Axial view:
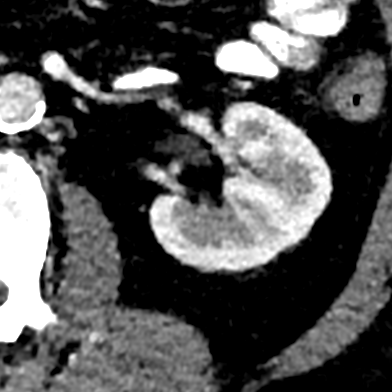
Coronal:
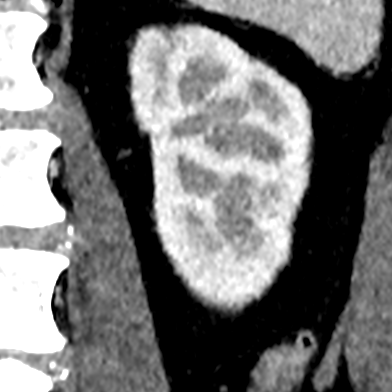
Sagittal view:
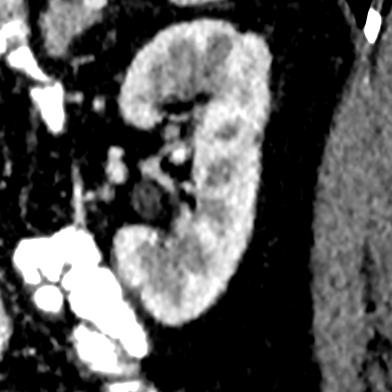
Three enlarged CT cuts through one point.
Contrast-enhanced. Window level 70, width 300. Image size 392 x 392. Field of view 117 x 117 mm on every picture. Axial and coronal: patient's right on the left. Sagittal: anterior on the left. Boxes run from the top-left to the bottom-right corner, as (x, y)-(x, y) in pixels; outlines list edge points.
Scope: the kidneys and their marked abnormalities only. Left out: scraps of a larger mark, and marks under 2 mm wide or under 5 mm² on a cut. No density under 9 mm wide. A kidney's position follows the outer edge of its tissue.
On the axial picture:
The left renal parenchyma is at (145, 98)-(337, 276); the slice crosses its middle third.
No focal abnormality is marked in the left kidney on this image.
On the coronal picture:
Left kidney tissue: (124, 20)-(318, 306).
No focal abnormality is recorded in the left kidney on this cut.
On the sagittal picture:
Left kidney tissue: (110, 14)-(277, 332).
The left kidney shows no marked focal abnormality here.